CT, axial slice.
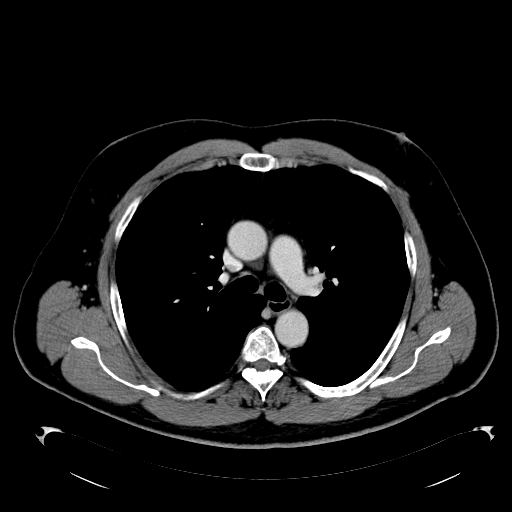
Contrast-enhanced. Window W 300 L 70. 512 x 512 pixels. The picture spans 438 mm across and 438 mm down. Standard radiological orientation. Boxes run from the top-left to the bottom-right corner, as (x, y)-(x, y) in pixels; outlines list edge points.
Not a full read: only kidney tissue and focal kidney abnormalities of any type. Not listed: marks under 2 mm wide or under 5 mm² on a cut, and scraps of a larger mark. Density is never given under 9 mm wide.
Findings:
The slice lies above the level of the kidneys, by about 18 cm; no kidney tissue is cut.